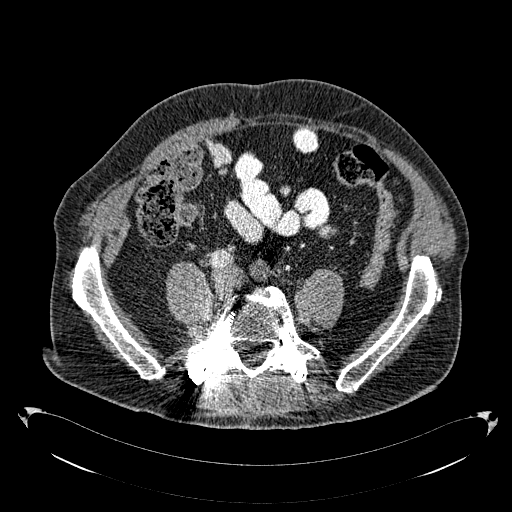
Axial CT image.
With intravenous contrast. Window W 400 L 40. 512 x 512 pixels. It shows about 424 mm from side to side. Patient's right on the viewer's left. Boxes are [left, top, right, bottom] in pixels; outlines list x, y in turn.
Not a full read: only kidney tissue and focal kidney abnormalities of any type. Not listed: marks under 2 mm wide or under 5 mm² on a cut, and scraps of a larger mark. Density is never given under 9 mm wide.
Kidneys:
The slice lies below the level of the kidney, by roughly 5 cm; no kidney tissue is cut.